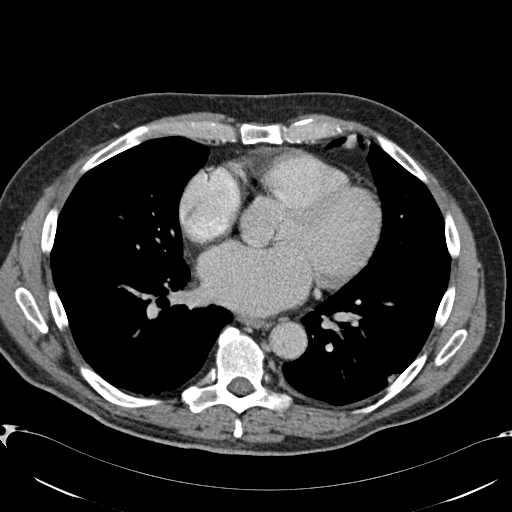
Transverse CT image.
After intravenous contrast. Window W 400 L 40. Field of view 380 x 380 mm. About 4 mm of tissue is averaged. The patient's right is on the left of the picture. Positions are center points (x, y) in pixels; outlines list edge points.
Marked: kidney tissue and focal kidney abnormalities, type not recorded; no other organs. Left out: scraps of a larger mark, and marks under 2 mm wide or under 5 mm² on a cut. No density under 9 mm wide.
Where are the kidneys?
No kidney is on this slice, which lies roughly 12 cm above the level of the kidney.
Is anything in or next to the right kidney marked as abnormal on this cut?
No.
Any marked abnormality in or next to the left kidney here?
No.